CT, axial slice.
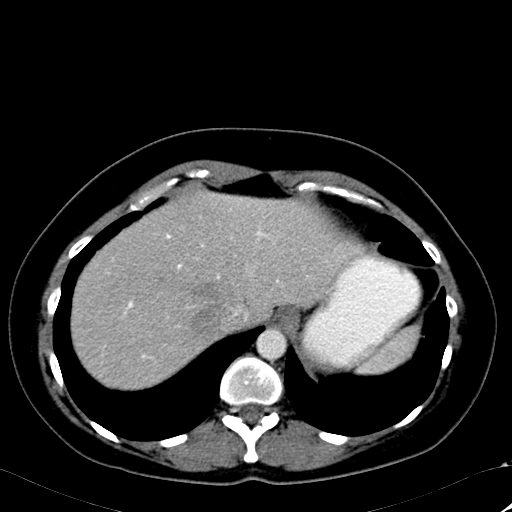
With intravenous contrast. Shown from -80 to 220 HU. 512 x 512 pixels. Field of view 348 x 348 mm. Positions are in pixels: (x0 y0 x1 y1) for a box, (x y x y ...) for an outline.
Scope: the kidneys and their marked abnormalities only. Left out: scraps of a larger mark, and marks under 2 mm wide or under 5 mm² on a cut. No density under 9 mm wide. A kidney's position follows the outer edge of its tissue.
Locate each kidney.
No kidney is on this slice, which lies less than 3 cm above the level of the kidneys.
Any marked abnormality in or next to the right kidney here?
No.
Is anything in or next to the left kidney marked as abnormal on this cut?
No.